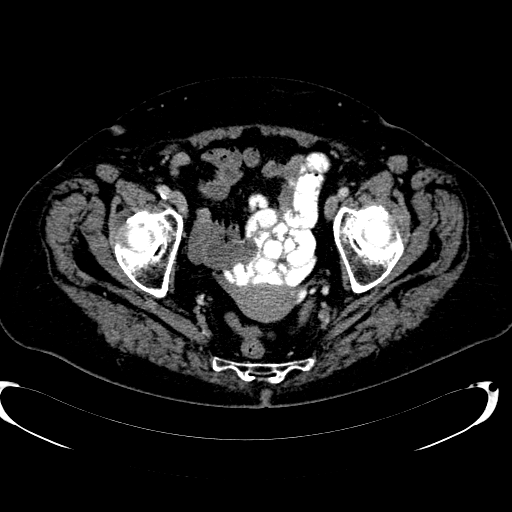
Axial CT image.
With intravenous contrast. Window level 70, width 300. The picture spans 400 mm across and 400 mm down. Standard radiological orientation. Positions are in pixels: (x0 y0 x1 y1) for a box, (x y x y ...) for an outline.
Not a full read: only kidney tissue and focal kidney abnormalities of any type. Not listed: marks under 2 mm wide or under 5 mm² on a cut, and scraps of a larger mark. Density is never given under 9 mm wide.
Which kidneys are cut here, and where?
This slice is roughly 11 cm below the level of the kidneys and shows no kidney.
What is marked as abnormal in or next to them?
None.